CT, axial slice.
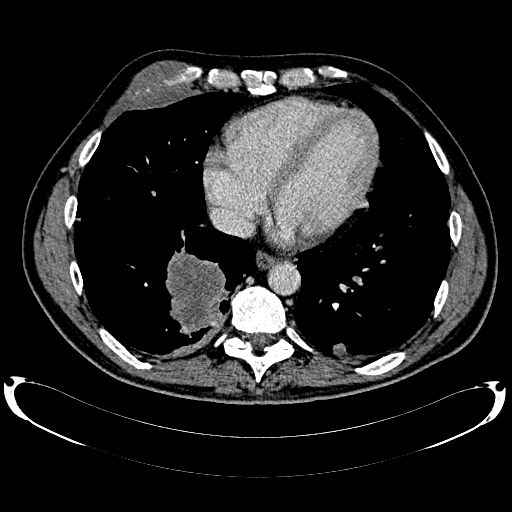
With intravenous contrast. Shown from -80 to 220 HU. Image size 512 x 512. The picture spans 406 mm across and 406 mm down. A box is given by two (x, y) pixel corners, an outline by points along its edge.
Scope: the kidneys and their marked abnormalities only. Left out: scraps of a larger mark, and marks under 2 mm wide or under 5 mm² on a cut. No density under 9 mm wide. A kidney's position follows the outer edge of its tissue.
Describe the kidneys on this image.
The slice lies above the level of the kidneys, by about 8 cm; no kidney tissue is cut.